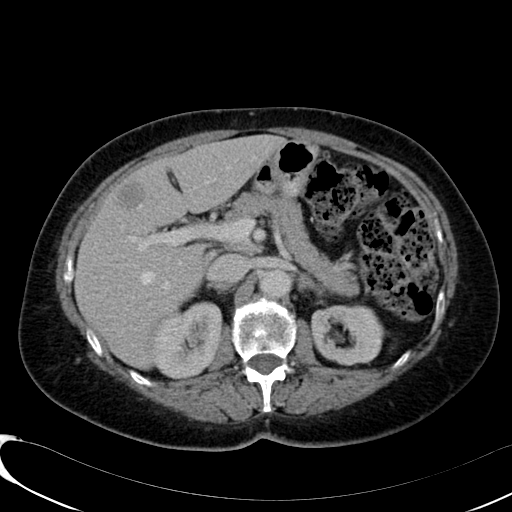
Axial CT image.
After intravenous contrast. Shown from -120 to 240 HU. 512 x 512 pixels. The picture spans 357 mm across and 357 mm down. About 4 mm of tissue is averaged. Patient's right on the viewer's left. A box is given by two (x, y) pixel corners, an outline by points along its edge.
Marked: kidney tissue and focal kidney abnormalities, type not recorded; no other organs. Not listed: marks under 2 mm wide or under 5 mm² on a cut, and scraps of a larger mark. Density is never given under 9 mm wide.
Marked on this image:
Right kidney tissue: (150, 301)-(224, 380), cut through its upper pole. The left renal parenchyma is at (309, 303)-(385, 368), at the level of its upper pole.
No focal abnormality is recorded in either kidney on this cut.